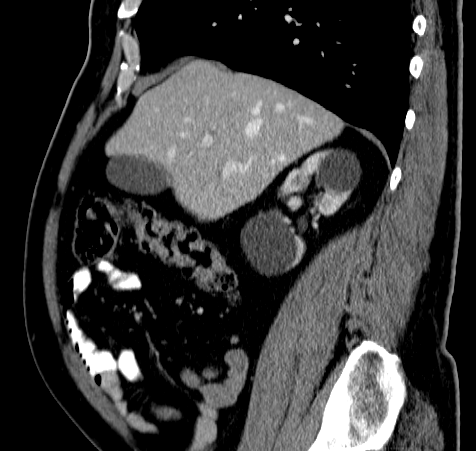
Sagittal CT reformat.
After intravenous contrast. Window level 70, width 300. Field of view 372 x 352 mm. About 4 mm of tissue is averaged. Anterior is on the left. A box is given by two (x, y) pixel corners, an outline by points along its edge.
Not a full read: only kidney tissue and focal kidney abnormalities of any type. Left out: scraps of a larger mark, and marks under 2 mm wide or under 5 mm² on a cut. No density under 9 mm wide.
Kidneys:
Right kidney tissue: in three parts, outline (321, 152) (327, 152) (327, 154) (322, 160) (318, 170) (319, 173) (323, 175) (322, 179) (325, 180) (326, 184) (321, 185) (315, 179) (310, 179) (307, 186) (304, 189) (293, 194) (284, 192) (283, 188) (288, 178) (289, 173) (301, 165) (309, 157), (288, 236)-(304, 270) and outline (324, 186) (327, 186) (331, 191) (329, 192) (335, 196) (339, 196) (342, 192) (351, 191) (350, 196) (342, 204) (340, 208) (333, 215) (328, 217) (324, 216) (321, 213) (315, 203) (322, 194) (324, 190).
[{"finding": "abnormality", "kidney": "right", "site": "lower pole", "size": "5.1 x 4.2 cm", "density": "mean about 10 HU, near water density", "location": "outline (260, 213) (275, 213) (282, 218) (291, 226) (290, 230) (293, 233) (295, 240) (296, 257) (294, 261) (283, 274) (275, 277) (266, 277) (255, 271) (242, 251) (240, 233) (247, 222)"},
{"finding": "abnormality", "kidney": "right", "site": "posterior upper pole", "size": "3.8 x 3.4 cm", "density": "attenuation near 5 HU, near water density, lower than the kidney tissue beside it (about 110 HU)", "location": "outline (328, 150) (348, 150) (350, 152) (354, 152) (356, 155) (361, 167) (362, 175) (358, 186) (354, 190) (344, 192) (340, 196) (333, 196) (329, 194) (332, 191) (325, 186) (326, 182) (321, 180) (323, 176) (320, 175) (318, 171) (318, 167) (322, 159) (328, 152)"}]